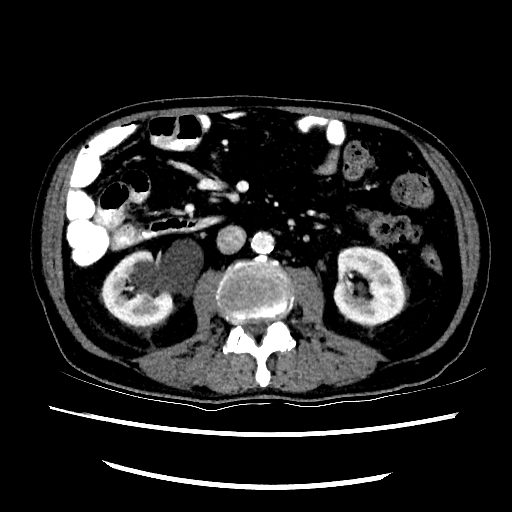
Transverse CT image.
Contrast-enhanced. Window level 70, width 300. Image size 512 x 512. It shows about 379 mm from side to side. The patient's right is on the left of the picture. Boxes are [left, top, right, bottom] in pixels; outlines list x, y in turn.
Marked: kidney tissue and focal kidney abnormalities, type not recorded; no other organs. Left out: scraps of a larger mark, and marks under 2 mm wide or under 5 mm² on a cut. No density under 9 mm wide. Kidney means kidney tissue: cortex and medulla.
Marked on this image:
Right kidney [99, 249, 175, 329]. The left renal parenchyma is at [333, 245, 407, 328].
No focal abnormality is recorded in either kidney on this cut.